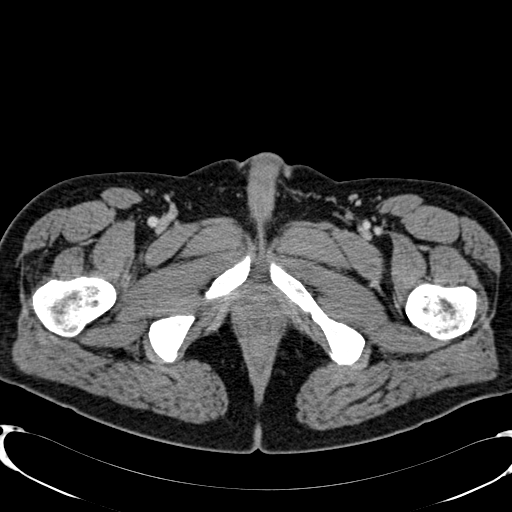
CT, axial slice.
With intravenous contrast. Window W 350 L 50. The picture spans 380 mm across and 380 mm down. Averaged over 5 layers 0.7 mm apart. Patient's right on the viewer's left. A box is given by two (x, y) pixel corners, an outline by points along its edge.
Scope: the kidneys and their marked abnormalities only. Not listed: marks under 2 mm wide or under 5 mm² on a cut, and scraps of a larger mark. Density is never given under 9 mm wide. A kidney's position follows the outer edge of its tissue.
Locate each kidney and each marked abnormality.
The slice lies below the level of the kidneys, by about 26 cm; no kidney tissue is cut.